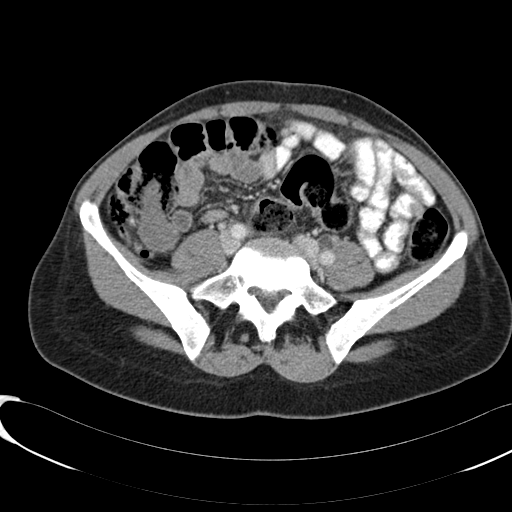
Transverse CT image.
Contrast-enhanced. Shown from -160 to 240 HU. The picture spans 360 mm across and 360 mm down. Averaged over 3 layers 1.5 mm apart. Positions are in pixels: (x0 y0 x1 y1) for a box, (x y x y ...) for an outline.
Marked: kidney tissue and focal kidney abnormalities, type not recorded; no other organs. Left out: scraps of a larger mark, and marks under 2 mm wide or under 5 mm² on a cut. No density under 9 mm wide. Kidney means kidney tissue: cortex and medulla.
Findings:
This slice is about 5 cm below the level of the kidneys and shows no kidney.